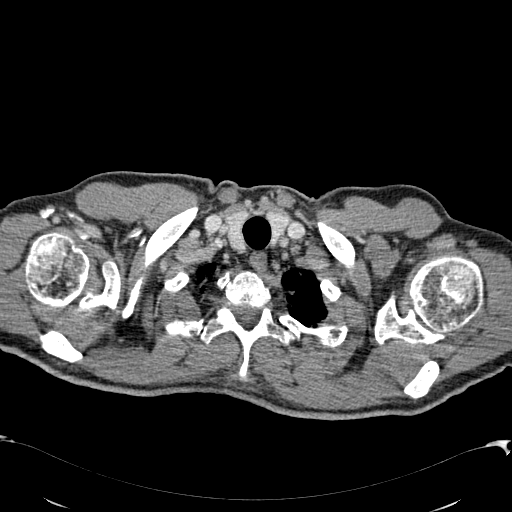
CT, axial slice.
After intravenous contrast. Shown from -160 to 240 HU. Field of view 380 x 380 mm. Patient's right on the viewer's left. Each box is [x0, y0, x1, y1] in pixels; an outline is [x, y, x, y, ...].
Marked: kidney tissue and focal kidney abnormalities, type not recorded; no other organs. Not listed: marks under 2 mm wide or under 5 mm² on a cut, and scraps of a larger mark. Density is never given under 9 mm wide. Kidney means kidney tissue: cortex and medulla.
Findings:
This slice is roughly 25 cm above the level of the kidneys and shows no kidney.